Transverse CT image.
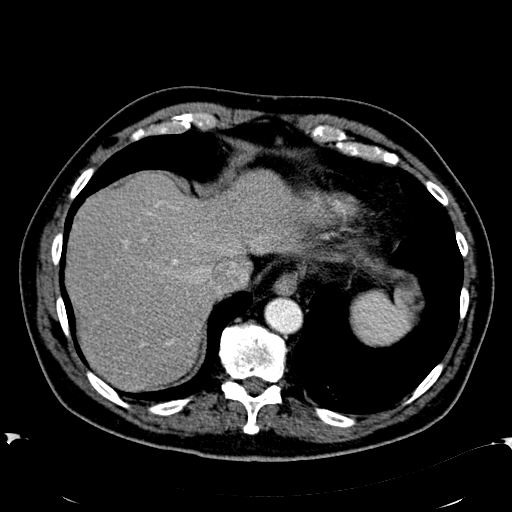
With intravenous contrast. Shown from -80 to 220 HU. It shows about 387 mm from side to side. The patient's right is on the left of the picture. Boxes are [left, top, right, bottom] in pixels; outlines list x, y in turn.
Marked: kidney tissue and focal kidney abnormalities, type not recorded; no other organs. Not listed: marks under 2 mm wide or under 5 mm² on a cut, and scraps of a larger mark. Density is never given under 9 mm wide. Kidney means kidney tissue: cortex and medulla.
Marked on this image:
This slice is about 3 cm above the level of the kidneys and shows no kidney.